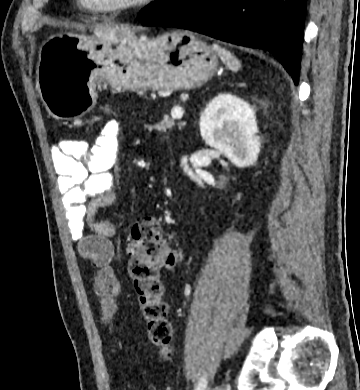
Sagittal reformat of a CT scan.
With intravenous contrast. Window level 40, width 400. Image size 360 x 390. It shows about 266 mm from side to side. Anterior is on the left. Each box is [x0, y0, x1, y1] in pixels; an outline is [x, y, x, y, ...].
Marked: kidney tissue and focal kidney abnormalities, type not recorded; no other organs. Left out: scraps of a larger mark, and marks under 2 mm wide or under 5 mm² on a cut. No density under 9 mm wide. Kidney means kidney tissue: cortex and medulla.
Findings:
Left kidney tissue: outline [221, 93, 231, 93, 237, 97, 240, 97, 249, 104, 254, 111, 255, 122, 257, 124, 259, 136, 259, 151, 257, 159, 248, 167, 238, 168, 233, 166, 227, 160, 226, 157, 219, 151, 209, 147, 201, 136, 201, 114, 208, 105, 208, 103].
The left kidney shows no marked focal lesion here.